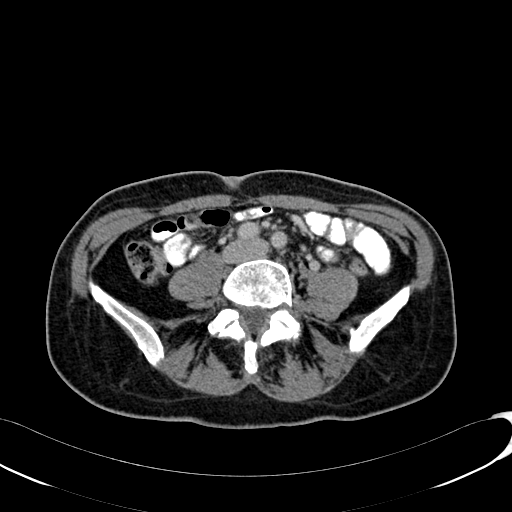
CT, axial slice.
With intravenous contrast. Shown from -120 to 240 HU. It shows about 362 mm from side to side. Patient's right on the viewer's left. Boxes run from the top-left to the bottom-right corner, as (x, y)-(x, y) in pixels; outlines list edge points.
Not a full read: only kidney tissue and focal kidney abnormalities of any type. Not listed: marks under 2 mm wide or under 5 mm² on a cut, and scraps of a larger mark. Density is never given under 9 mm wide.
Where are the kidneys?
The slice lies below the level of the kidneys, by about 4 cm; no kidney tissue is cut.
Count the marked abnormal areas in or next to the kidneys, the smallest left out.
None.